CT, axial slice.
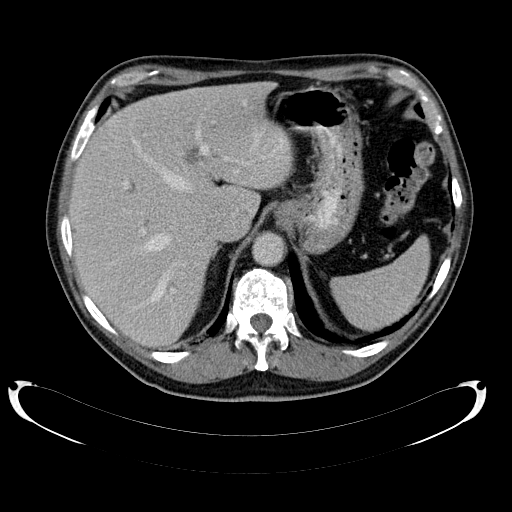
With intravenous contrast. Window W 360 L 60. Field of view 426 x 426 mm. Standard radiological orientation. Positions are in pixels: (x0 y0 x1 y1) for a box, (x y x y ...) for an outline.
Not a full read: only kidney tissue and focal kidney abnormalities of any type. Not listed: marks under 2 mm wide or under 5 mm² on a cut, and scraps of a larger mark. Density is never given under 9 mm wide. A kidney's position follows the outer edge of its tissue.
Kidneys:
This slice is less than 3 cm above the level of the kidneys and shows no kidney.